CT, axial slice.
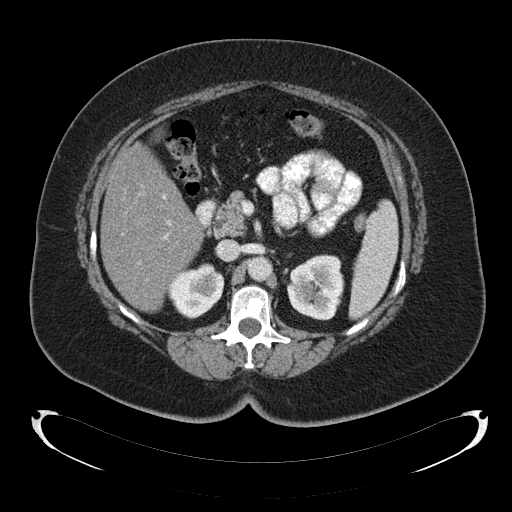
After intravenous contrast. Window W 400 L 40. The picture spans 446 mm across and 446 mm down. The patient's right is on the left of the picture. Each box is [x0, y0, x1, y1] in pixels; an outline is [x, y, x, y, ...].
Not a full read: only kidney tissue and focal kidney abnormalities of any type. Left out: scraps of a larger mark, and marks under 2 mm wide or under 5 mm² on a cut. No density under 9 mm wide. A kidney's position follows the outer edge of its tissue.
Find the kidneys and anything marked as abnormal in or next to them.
Right kidney tissue: [169, 263, 226, 320], cut through its upper pole. Left kidney tissue: [285, 254, 345, 322], cut through its upper pole.
| Finding | Site and notes | Size | Density | Location |
|---|---|---|---|---|
| focal lesion, left kidney | only its edge is cut here | - | - | [302, 295, 310, 303] |
No focal abnormality is marked in the right kidney on this image.